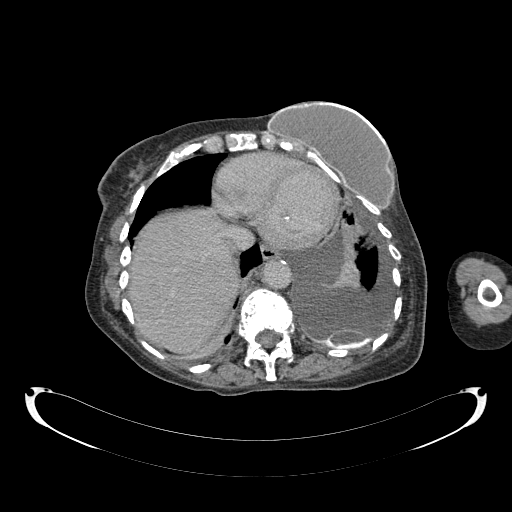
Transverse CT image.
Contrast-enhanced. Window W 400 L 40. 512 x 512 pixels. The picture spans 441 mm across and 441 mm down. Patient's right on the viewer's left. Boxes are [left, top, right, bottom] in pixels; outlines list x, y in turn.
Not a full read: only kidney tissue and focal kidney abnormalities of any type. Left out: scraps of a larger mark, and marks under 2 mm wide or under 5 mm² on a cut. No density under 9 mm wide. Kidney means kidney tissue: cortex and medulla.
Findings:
This slice is about 3 cm above the level of the kidneys and shows no kidney.